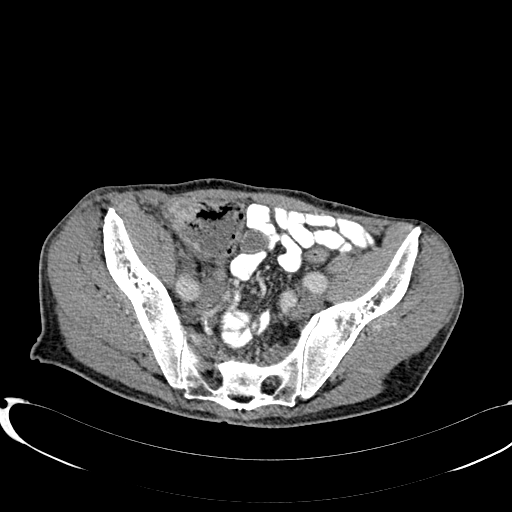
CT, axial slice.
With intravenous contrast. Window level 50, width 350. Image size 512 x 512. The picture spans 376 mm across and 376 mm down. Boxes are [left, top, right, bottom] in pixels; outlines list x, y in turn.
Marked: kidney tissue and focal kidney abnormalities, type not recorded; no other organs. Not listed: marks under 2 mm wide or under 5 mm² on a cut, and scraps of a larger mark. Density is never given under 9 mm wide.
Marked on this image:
This slice is about 12 cm below the level of the kidneys and shows no kidney.